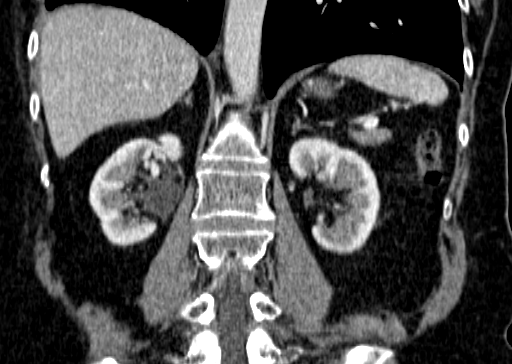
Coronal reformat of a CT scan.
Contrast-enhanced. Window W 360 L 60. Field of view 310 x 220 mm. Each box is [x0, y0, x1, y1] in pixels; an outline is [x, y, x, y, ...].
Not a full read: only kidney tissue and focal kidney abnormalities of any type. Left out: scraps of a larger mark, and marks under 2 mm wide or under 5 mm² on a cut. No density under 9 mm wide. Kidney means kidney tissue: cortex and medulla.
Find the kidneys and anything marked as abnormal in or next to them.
Right kidney tissue: in two parts, outline [134, 139, 150, 139, 153, 148, 149, 152, 149, 158, 145, 161, 142, 161, 137, 166, 130, 178, 125, 183, 122, 190, 123, 193, 117, 207, 122, 209, 121, 212, 123, 215, 132, 216, 140, 223, 154, 223, 156, 227, 150, 235, 134, 245, 116, 245, 109, 240, 107, 234, 102, 227, 99, 215, 92, 207, 92, 204, 89, 200, 89, 189, 91, 187, 92, 181, 97, 176, 98, 171, 102, 165, 108, 159, 111, 158, 117, 152, 118, 149] and outline [162, 134, 171, 134, 172, 136, 177, 136, 178, 137, 178, 155, 179, 158, 177, 159, 169, 158, 166, 153, 166, 150, 163, 143, 159, 140, 159, 137]. The left renal parenchyma is at [287, 137, 381, 257].
No focal lesion is recorded in either kidney on this cut.